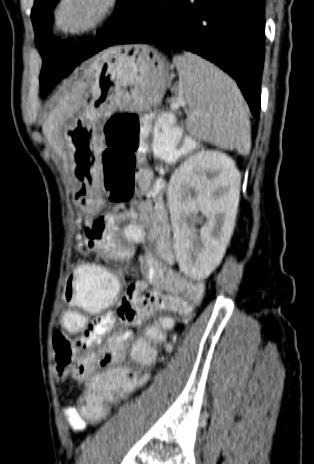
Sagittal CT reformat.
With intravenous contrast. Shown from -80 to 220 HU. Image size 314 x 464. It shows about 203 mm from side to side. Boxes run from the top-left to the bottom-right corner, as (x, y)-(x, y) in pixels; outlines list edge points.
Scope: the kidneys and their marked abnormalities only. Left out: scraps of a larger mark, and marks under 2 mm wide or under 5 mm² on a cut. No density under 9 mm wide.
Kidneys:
Left kidney tissue: outline (198, 153) (224, 153) (235, 162) (240, 174) (237, 216) (234, 224) (233, 234) (231, 236) (230, 243) (227, 247) (227, 252) (217, 269) (208, 278) (199, 283) (188, 278) (184, 274) (181, 274) (179, 271) (179, 266) (174, 255) (173, 224) (167, 197) (169, 182) (180, 165).
No focal abnormality is marked in the left kidney on this image.